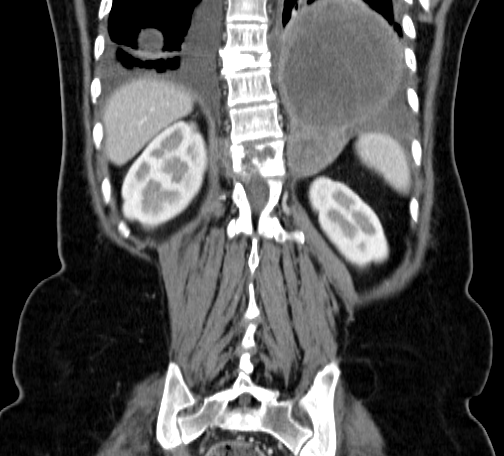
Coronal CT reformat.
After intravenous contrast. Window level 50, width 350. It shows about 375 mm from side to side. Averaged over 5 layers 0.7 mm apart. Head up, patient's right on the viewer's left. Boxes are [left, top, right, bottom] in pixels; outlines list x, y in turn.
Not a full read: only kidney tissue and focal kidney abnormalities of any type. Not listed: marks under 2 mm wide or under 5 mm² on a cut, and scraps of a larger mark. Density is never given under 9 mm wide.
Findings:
Right kidney [120, 119, 210, 230]. Left kidney tissue: [308, 175, 390, 268].
No focal abnormality is marked in either kidney on this image.